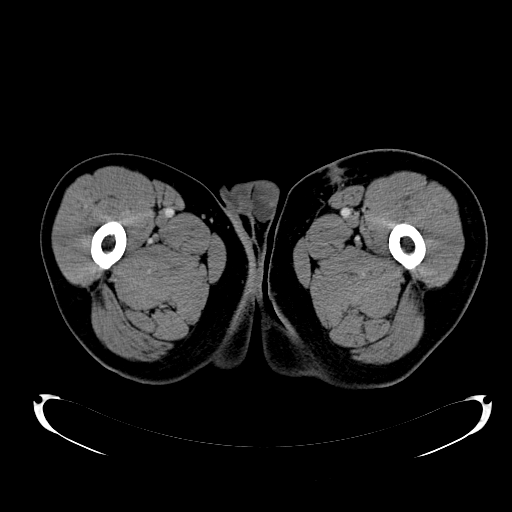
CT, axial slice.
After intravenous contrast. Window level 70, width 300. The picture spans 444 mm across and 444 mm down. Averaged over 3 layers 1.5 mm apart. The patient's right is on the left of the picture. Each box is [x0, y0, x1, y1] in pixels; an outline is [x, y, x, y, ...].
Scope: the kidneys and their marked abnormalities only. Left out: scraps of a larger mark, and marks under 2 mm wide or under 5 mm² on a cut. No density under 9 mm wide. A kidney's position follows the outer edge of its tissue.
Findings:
No kidney is on this slice, which lies roughly 29 cm below the level of the kidneys.